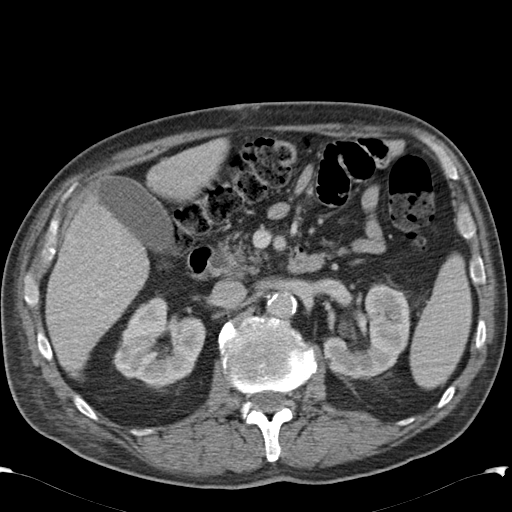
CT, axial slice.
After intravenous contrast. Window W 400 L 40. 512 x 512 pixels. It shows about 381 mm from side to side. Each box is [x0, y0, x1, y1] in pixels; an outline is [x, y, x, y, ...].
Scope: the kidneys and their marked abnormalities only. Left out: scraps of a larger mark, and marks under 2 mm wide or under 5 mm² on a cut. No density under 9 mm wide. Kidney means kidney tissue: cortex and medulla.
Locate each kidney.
Right kidney tissue: outline [152, 298, 161, 298, 166, 302, 167, 306, 165, 328, 157, 338, 152, 348, 153, 350, 158, 352, 158, 360, 165, 360, 173, 354, 180, 323, 184, 318, 196, 318, 204, 325, 205, 329, 205, 342, 200, 354, 195, 361, 192, 371, 179, 381, 159, 389, 152, 389, 147, 387, 145, 383, 139, 379, 126, 378, 114, 363, 115, 354, 123, 341, 123, 332, 128, 327, 128, 323, 131, 316, 137, 308, 141, 305, 147, 304]. Left kidney tissue: outline [381, 285, 393, 287, 398, 290, 407, 300, 410, 309, 411, 319, 410, 337, 408, 338, 407, 344, 398, 358, 397, 362, 389, 370, 379, 375, 350, 378, 342, 373, 333, 370, 329, 366, 332, 361, 329, 358, 326, 359, 325, 357, 324, 343, 329, 338, 341, 338, 346, 341, 347, 348, 351, 350, 363, 350, 367, 349, 370, 346, 369, 323, 372, 317, 368, 315, 366, 312, 365, 300, 371, 288], at the level of its interpolar region.
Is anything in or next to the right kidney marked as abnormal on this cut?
No. No focal abnormality is marked in the right kidney on this image.
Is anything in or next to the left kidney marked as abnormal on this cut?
Yes. 6 by 3 mm focal abnormality of the left kidney, medial part, at [320, 336, 330, 342]. The left kidney has a focal abnormality of 5 by 4 mm, posteromedial part, at [325, 357, 333, 366].